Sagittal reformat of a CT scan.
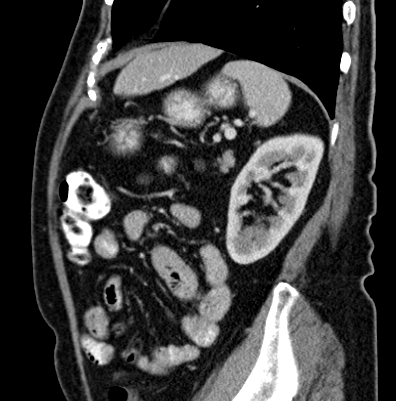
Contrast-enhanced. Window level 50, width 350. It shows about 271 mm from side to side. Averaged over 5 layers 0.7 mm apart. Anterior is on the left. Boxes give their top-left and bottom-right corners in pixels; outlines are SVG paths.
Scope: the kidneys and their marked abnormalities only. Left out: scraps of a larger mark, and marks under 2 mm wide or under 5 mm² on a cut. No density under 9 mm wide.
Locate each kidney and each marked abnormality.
Left kidney tissue: x1=224 y1=132 x2=326 y2=267.
No focal abnormality is marked in the left kidney on this image.